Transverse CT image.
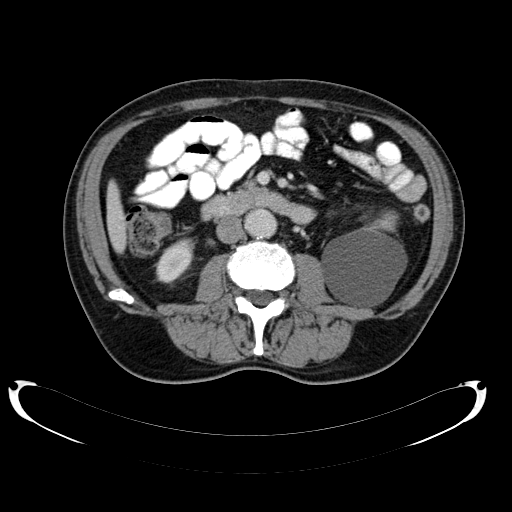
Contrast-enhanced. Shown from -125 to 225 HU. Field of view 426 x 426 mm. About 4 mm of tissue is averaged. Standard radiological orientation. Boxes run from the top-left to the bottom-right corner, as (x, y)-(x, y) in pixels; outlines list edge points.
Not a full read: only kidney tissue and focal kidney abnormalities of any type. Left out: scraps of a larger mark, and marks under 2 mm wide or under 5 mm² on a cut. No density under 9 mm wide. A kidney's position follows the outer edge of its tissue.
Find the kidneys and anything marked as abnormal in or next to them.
Right kidney (155, 238)-(195, 284), cut through its lower third. Left kidney (377, 210)-(397, 231).
73 mm focal abnormality of the left kidney, outline (363, 229) (381, 233) (400, 242) (408, 255) (406, 268) (397, 282) (393, 293) (384, 302) (373, 307) (351, 306) (338, 301) (329, 291) (325, 284) (321, 266) (321, 256) (323, 250) (333, 238) (337, 236) (344, 236) (353, 231); average density 5 HU, near water density, hypodense to the adjacent parenchyma (60 HU).